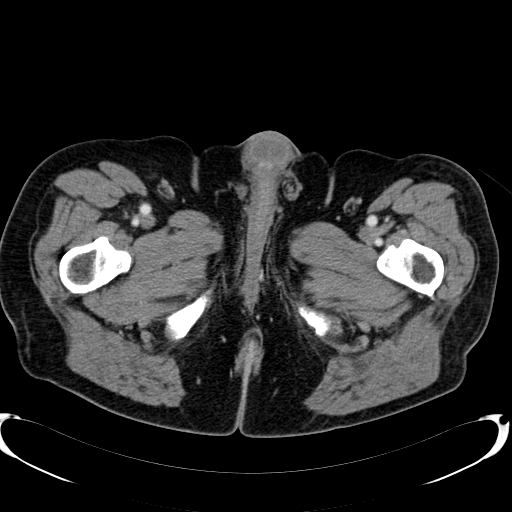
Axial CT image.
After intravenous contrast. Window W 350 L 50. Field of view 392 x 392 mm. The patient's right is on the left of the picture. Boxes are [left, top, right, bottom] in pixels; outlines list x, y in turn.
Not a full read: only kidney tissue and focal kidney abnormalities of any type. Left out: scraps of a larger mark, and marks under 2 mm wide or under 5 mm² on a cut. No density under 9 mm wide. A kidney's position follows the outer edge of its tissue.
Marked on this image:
No kidney is on this slice, which lies about 21 cm below the level of the kidneys.